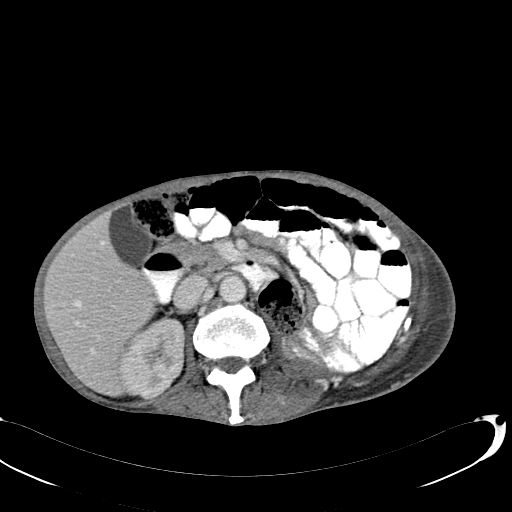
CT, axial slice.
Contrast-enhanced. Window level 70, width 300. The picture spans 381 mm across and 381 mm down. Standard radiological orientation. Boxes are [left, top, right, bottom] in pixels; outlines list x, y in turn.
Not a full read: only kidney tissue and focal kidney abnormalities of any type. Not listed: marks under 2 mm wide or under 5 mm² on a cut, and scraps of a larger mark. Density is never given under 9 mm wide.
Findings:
The right renal parenchyma is at [118, 317, 187, 401], at the level of its upper pole. The left kidney is not seen on this cut.
No abnormality is recorded in the right kidney on this cut.